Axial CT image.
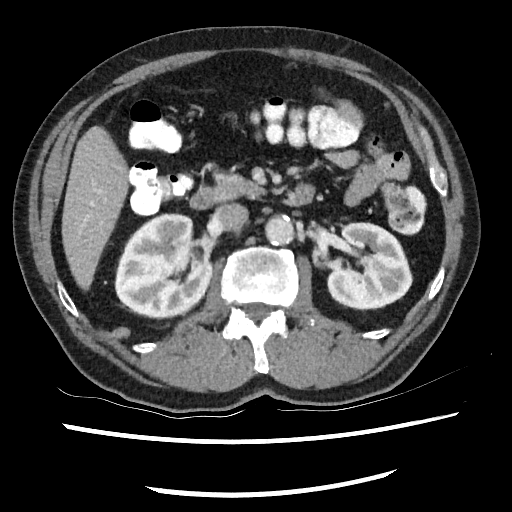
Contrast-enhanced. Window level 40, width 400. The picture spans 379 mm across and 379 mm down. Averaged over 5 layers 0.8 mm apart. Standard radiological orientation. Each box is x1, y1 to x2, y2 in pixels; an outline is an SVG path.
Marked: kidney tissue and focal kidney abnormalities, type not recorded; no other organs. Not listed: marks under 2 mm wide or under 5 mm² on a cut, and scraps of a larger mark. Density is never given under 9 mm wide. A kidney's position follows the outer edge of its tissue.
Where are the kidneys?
Right kidney tissue: outline M163 214L182 215L188 217L192 222V252L187 255L186 261L181 267L177 268L173 272L168 279L176 283L183 282L192 271L194 263L201 258H205L211 263L212 275L203 297L185 313L171 317H152L140 314L123 304L116 289L117 269L125 250V247L135 232L144 224Z. Left kidney tissue: outline M350 223H370L374 224L375 226L384 228L386 231L392 234L400 243L401 248L403 249L404 256L407 259L409 271L411 272L412 276L411 286L409 287L407 293L401 299L394 301L393 303L387 304L385 307L381 308L358 309L347 307L346 305L340 304L331 296L330 291L328 290L327 278L332 270L349 269L361 274L365 271L366 263L374 253L372 248L369 246H366L363 249H357L356 247L351 246L346 240L343 239V227Z, at the level of its interpolar region.
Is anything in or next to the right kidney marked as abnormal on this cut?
No. No focal abnormality is marked in the right kidney on this image.
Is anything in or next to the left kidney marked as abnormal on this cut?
No. No focal abnormality is marked in the left kidney on this image.